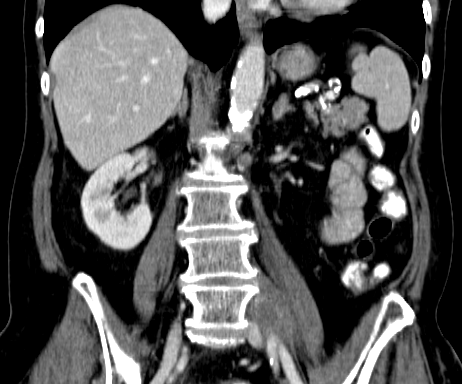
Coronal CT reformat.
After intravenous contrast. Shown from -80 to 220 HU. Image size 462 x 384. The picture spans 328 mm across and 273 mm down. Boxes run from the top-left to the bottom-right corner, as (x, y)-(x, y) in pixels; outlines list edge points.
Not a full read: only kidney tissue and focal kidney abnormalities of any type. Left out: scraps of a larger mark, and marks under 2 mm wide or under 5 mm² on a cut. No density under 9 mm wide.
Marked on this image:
The right renal parenchyma is at (79, 147)-(154, 251). The left kidney is not seen on this cut.
No focal abnormality is marked in the right kidney on this image.